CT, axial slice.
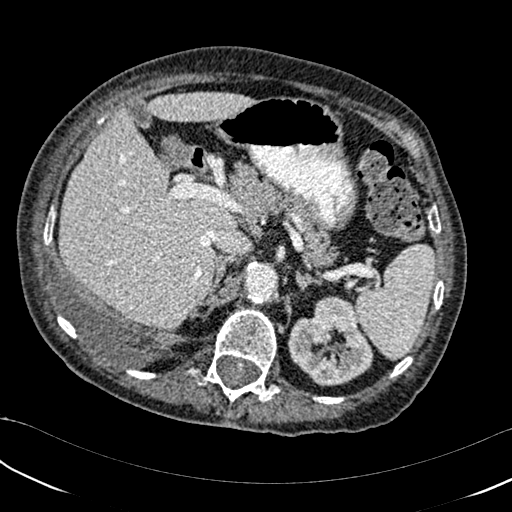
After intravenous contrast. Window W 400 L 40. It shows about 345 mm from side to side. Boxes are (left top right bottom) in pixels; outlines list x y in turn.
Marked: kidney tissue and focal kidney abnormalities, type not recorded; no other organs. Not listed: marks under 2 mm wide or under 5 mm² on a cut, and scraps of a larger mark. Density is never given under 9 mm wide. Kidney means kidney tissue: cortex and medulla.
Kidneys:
The right renal fossa holds no kidney. Left kidney tissue: outline (326 298 340 298 341 300 347 301 350 304 350 306 352 307 352 311 357 319 359 330 358 331 367 341 372 352 371 367 367 371 363 372 359 377 354 378 353 380 348 381 347 383 344 383 342 385 326 386 316 383 299 365 295 364 292 361 291 353 289 352 289 334 291 333 292 326 296 324 300 319 314 318 316 314 316 309 318 308 319 301 325 300).
No focal abnormality is marked in the left kidney on this image.